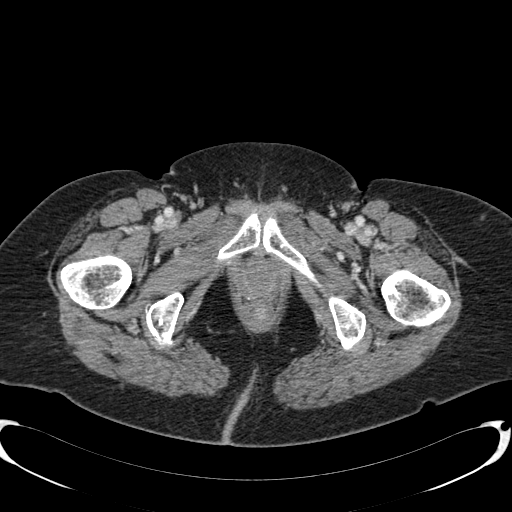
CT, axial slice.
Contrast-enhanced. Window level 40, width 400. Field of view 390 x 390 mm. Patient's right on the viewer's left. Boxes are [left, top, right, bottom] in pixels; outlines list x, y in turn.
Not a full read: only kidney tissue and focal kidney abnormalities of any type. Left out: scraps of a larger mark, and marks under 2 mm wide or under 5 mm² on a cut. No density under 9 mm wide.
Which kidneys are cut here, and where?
This slice is about 20 cm below the level of the kidney and shows no kidney.
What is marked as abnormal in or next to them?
None.